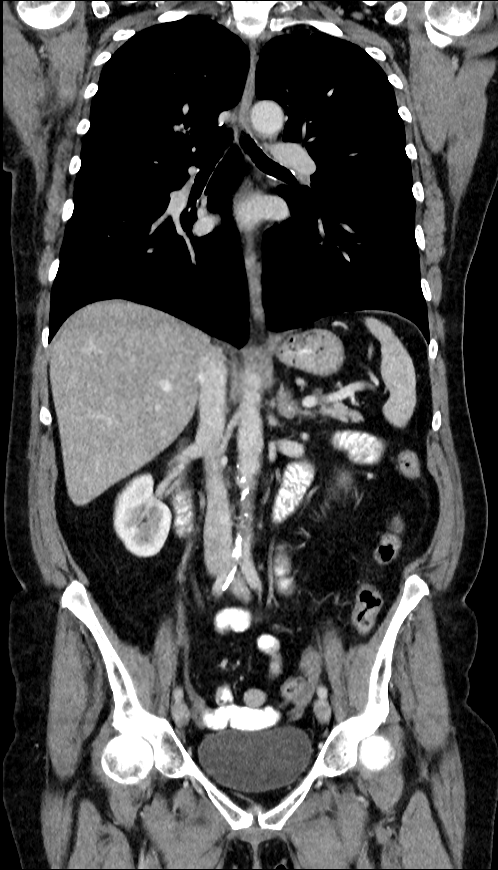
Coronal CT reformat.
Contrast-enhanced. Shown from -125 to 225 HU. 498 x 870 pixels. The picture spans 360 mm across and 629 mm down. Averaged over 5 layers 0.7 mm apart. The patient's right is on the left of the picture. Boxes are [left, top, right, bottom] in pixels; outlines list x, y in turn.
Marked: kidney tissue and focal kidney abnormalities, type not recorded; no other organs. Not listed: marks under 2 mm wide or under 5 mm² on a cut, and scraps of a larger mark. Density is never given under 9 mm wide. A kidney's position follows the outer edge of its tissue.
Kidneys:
Right kidney tissue: [112, 474, 173, 558]. No left kidney on this image.
No focal lesion is recorded in the right kidney on this cut.